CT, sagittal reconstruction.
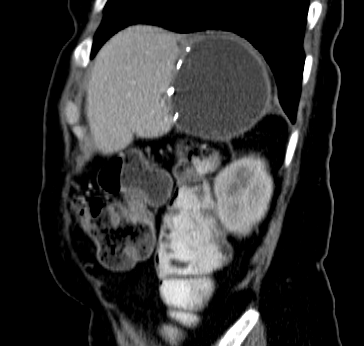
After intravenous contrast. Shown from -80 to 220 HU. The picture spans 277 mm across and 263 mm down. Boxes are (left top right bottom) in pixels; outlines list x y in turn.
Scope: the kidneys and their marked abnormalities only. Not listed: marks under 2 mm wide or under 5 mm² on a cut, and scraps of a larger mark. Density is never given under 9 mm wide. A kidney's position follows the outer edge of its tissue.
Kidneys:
Right kidney (212 153 276 236).
No focal abnormality is marked in the right kidney on this image.